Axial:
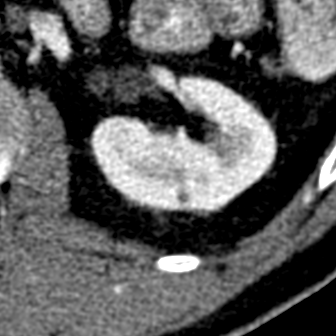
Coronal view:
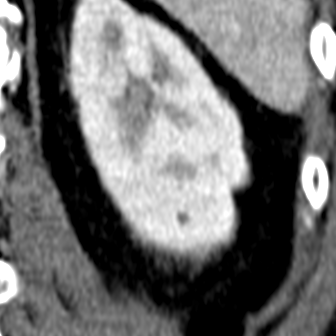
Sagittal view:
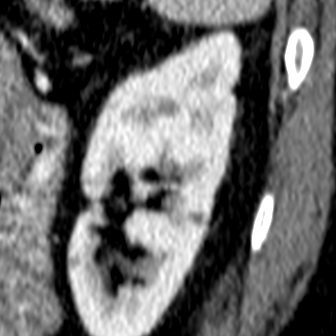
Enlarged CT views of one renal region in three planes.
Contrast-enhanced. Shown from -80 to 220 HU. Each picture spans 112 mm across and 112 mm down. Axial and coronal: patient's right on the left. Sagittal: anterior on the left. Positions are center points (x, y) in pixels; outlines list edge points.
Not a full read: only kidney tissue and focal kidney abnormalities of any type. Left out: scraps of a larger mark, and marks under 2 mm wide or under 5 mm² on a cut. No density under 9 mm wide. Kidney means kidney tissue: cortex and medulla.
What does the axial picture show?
Left kidney tissue: outline (185, 80) (211, 80) (223, 85) (225, 89) (236, 91) (243, 100) (247, 100) (263, 114) (268, 121) (268, 126) (275, 133) (277, 139) (277, 152) (268, 172) (261, 177) (256, 184) (251, 184) (245, 193) (240, 193) (233, 198) (231, 202) (221, 206) (217, 211) (158, 211) (154, 206) (135, 204) (131, 202) (129, 198) (122, 195) (116, 187) (103, 176) (98, 160) (94, 158) (94, 152) (92, 150) (92, 132) (94, 128) (97, 127) (101, 121) (106, 121) (111, 118) (129, 118) (143, 123) (144, 126) (150, 132) (154, 132) (156, 136) (183, 136) (195, 141) (197, 145) (208, 145) (212, 137) (209, 122) (205, 120) (205, 116) (201, 112) (192, 109) (191, 106) (187, 104) (182, 95) (182, 83).
5 x 4 mm lesion of the left kidney, posterior part, at center (184, 196).
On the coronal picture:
Left kidney tissue: outline (80, 0) (123, 0) (133, 6) (139, 14) (154, 16) (159, 22) (171, 29) (179, 39) (185, 43) (187, 49) (193, 53) (205, 73) (218, 88) (237, 116) (241, 128) (241, 139) (248, 160) (248, 175) (246, 182) (238, 189) (234, 196) (233, 200) (236, 208) (235, 229) (220, 247) (213, 248) (201, 256) (193, 253) (178, 253) (168, 248) (158, 248) (138, 235) (127, 221) (118, 205) (113, 201) (101, 174) (95, 166) (86, 143) (79, 107) (75, 99) (71, 80) (74, 17).
Lesion of the left kidney, at center (184, 218); under 5 mm on this cut.
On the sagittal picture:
Left kidney tissue: outline (224, 31) (231, 32) (236, 37) (240, 48) (240, 73) (238, 82) (234, 88) (234, 98) (238, 104) (238, 112) (234, 117) (234, 126) (229, 147) (229, 162) (214, 196) (211, 219) (207, 223) (202, 246) (197, 251) (190, 273) (184, 278) (182, 286) (177, 291) (155, 326) (146, 335) (91, 335) (83, 324) (82, 317) (73, 296) (73, 286) (69, 279) (69, 266) (75, 260) (69, 256) (69, 245) (77, 223) (83, 220) (89, 209) (89, 200) (83, 189) (84, 160) (89, 151) (91, 138) (103, 106) (112, 91) (125, 78) (140, 70) (155, 67) (208, 34) (216, 34).
The left kidney has a lesion of 5 x 5 mm, posterior part, at center (196, 218).
The lesion at center (184, 196) (axial), center (184, 218) (coronal) and center (196, 218) (sagittal) is one and the same: left kidney, posterior part, at the junction of the lower pole and interpolar region, 3 x 5 x 4 mm (transverse x AP x craniocaudal).